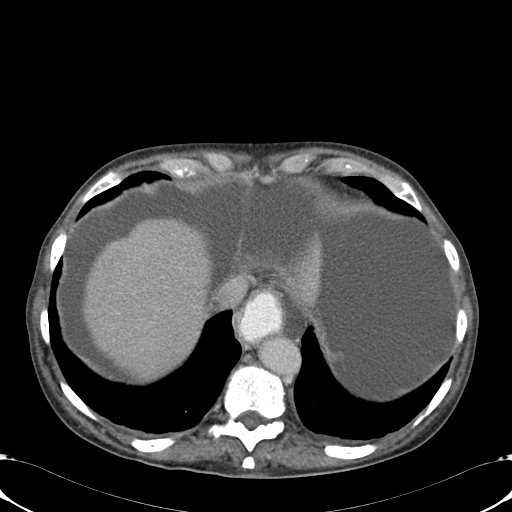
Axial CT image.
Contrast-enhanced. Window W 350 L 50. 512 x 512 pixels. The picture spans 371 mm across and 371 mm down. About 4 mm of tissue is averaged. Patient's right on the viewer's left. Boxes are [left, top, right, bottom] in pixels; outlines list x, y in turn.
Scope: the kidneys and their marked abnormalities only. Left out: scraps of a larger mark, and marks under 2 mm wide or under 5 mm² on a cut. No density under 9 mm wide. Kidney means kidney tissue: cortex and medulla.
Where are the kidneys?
The slice lies above the level of the kidneys, by about 9 cm; no kidney tissue is cut.
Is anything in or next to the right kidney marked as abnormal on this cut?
No.
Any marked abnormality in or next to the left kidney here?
No.